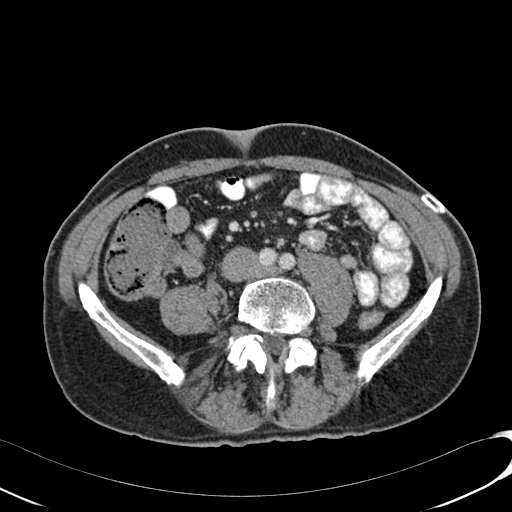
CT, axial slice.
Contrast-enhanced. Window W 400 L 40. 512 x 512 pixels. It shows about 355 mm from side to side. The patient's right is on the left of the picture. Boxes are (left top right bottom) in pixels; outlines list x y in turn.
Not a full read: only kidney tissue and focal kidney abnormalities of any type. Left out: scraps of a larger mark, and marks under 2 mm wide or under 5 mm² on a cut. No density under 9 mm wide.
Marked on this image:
This slice is about 3 cm below the level of the kidneys and shows no kidney.